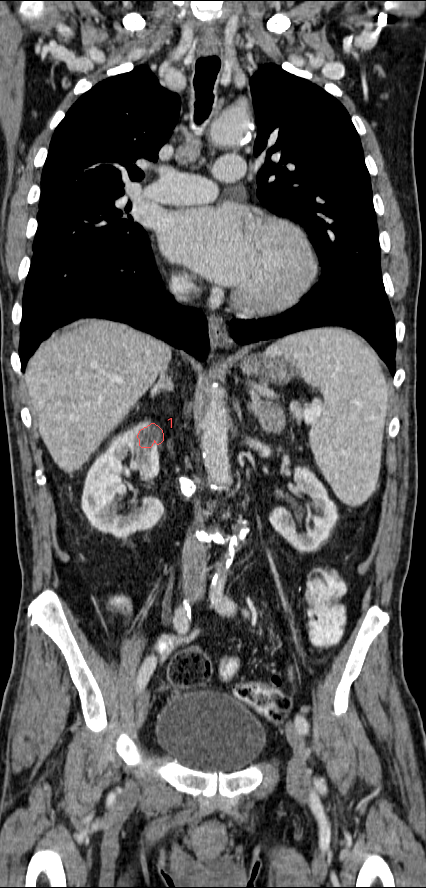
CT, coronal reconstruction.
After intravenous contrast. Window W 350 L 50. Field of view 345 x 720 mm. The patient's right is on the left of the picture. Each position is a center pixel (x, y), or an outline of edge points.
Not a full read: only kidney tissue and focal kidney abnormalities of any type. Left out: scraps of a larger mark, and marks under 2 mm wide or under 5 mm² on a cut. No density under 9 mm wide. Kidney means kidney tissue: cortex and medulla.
Right kidney tissue: outline (138, 422) (153, 422) (152, 426) (144, 430) (139, 436) (139, 437) (142, 439) (141, 444) (143, 446) (149, 446) (152, 443) (153, 439) (156, 439) (158, 442) (162, 442) (160, 449) (159, 472) (154, 479) (141, 479) (138, 475) (138, 472) (141, 471) (140, 470) (122, 470) (118, 478) (127, 487) (119, 499) (119, 501) (116, 503) (119, 505) (119, 511) (121, 513) (128, 513) (132, 505) (137, 505) (140, 503) (145, 496) (153, 496) (155, 498) (159, 498) (163, 507) (163, 513) (156, 526) (152, 529) (148, 529) (146, 531) (138, 531) (128, 537) (120, 537) (118, 535) (113, 535) (111, 533) (99, 531) (92, 526) (89, 519) (84, 513) (82, 496) (87, 477) (91, 468) (100, 458) (111, 442) (120, 433) (122, 433) (126, 429). Left kidney tissue: outline (299, 466) (309, 468) (314, 473) (316, 478) (325, 486) (327, 493) (329, 494) (331, 500) (335, 503) (337, 509) (337, 522) (335, 528) (327, 541) (315, 553) (300, 553) (281, 535) (279, 535) (273, 528) (269, 520) (272, 510) (279, 506) (288, 509) (290, 513) (290, 522) (300, 533) (303, 533) (306, 530) (307, 525) (311, 527) (313, 526) (312, 518) (316, 515) (316, 510) (311, 503) (309, 497) (306, 494) (303, 494) (298, 489) (294, 481) (295, 469).
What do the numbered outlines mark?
1. 20 x 16 mm abnormality of the right kidney, medial upper pole.